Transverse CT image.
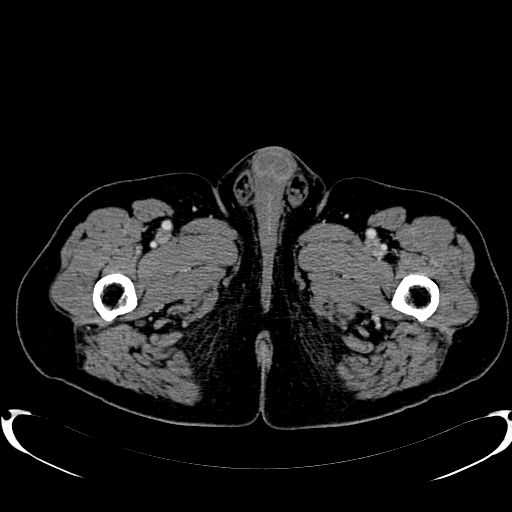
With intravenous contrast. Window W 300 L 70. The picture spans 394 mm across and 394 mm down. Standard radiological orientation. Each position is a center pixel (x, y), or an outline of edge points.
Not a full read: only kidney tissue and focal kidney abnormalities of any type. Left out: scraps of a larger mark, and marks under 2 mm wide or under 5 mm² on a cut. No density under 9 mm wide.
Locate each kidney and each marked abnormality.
This slice is roughly 25 cm below the level of the kidneys and shows no kidney.